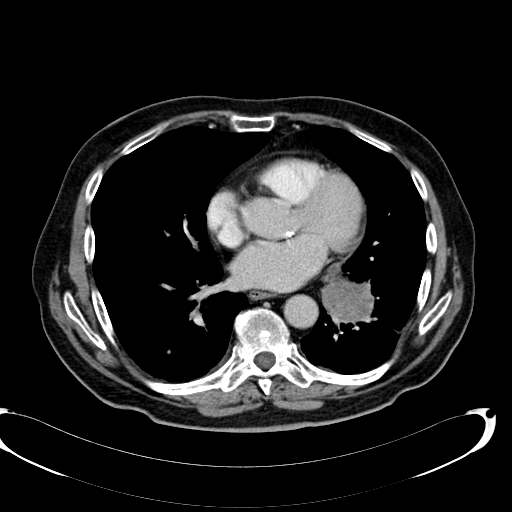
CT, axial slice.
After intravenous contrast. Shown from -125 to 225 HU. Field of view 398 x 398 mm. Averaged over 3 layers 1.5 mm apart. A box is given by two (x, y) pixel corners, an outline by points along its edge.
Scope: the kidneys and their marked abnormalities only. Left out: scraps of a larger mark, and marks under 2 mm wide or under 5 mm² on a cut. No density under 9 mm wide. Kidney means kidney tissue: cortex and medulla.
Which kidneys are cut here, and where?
The slice lies above the level of the kidneys, by roughly 11 cm; no kidney tissue is cut.
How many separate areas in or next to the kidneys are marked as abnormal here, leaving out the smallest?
None.